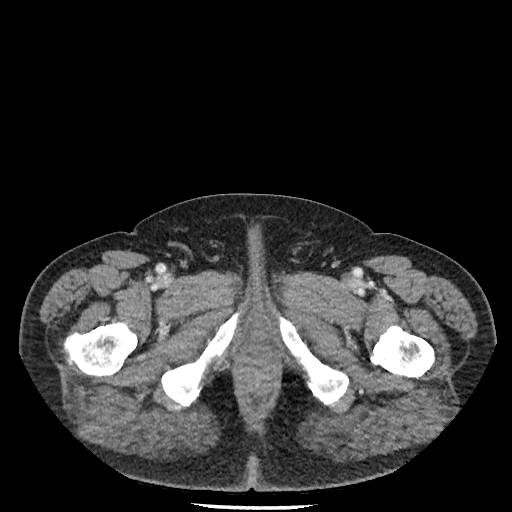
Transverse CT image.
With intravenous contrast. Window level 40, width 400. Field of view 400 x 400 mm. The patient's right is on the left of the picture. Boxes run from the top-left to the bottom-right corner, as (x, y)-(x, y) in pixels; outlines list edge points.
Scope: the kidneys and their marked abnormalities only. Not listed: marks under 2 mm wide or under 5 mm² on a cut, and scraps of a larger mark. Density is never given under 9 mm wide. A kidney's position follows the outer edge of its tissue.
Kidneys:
The slice lies below the level of the kidney, by roughly 21 cm; no kidney tissue is cut.